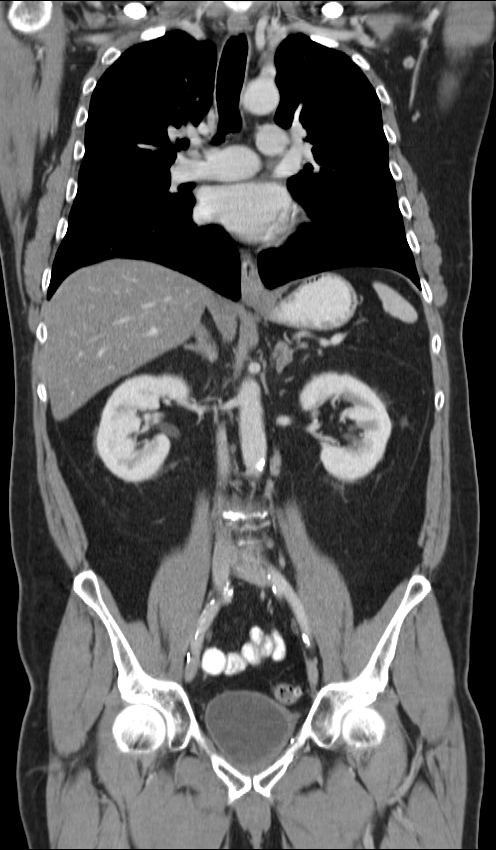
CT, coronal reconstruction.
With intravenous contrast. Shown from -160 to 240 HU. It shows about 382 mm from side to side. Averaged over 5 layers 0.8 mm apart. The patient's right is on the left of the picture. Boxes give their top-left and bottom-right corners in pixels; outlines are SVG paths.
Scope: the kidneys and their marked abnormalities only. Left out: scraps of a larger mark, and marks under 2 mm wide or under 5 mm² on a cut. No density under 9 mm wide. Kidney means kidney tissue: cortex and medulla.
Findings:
Right kidney tissue: outline M167 374L176 375L183 379L189 387L188 396L183 400H172L167 394H160L158 397V409H149L147 411L139 412L137 414V415L140 418V427L131 435L137 438L142 444H145L157 435H165L169 437L171 443L169 454L150 479L141 482H130L123 480L109 470L99 454L97 446V433L100 422V416L104 410V407L109 397L122 382L131 377L136 376L158 377Z. Left kidney tissue: outline M324 374L350 375L365 384L377 394L383 402L390 419L391 432L387 441L384 455L372 469L359 479L338 478L324 467V464L321 460V451L323 447L327 444L337 447H351L364 435V430L360 425L349 419L348 409L352 404L348 399L338 395L327 397L316 405V411L314 412L307 411L302 405L300 394L303 388L315 377Z.
No focal abnormality is marked in either kidney on this image.